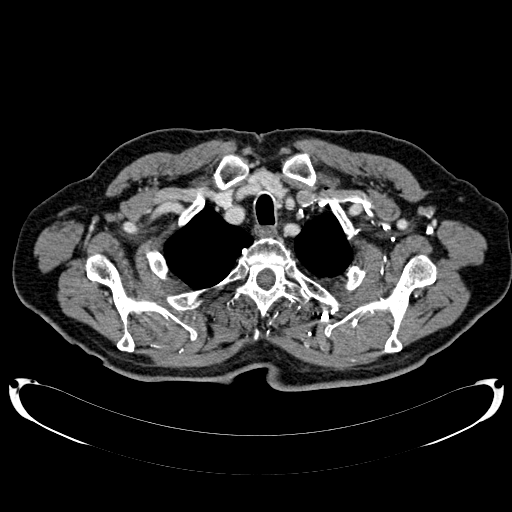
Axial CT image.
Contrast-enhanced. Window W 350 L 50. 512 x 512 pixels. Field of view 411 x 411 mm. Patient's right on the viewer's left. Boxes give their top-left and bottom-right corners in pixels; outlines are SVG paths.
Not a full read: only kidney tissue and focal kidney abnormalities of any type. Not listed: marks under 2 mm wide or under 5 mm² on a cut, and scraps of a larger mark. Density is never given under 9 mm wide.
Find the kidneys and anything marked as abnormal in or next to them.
This slice is roughly 25 cm above the level of the kidneys and shows no kidney.